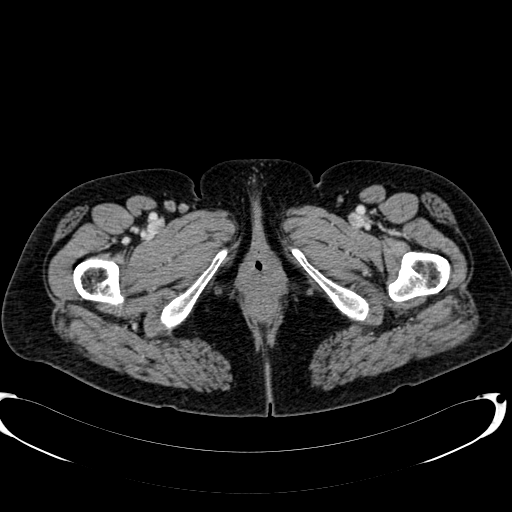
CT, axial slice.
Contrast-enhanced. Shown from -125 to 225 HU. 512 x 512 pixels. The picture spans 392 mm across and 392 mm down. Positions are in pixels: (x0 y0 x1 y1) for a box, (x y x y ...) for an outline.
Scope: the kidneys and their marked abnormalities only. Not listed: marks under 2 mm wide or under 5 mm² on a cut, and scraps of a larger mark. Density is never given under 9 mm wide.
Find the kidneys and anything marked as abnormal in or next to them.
This slice is about 22 cm below the level of the kidneys and shows no kidney.